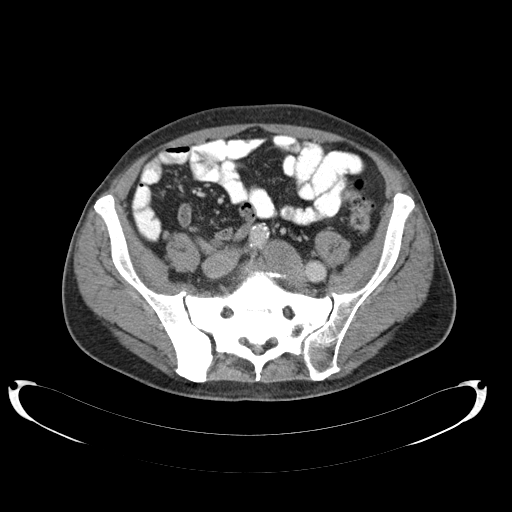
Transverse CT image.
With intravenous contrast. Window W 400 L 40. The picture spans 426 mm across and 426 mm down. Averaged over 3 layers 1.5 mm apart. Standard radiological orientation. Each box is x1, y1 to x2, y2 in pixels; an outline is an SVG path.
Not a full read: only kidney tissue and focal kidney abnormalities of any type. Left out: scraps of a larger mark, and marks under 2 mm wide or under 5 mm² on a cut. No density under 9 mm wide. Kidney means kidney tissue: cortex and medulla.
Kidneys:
No kidney is on this slice, which lies about 7 cm below the level of the kidneys.